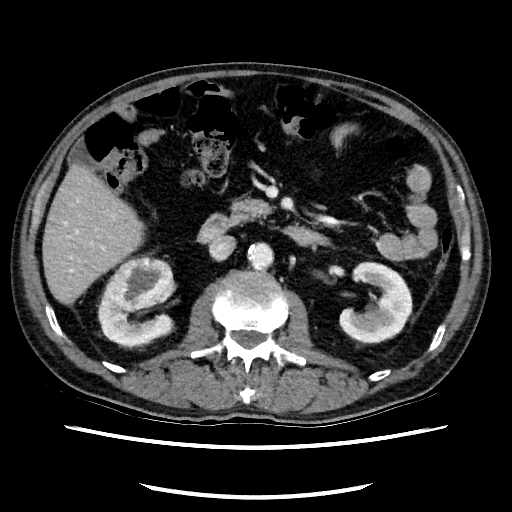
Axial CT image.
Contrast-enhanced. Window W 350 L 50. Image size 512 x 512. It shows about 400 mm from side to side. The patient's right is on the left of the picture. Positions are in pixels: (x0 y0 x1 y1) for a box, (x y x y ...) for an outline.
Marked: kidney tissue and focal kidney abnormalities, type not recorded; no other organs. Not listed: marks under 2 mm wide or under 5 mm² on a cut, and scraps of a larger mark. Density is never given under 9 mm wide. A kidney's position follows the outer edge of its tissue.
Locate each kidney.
Right kidney tissue: outline (139 258 150 258 153 260 161 261 168 266 174 275 174 289 172 294 166 301 148 304 139 310 132 312 128 316 128 319 131 323 143 323 147 320 153 319 156 316 166 315 173 320 174 327 172 331 167 335 154 339 147 344 137 346 124 346 115 343 106 337 102 331 99 318 99 310 106 286 109 283 111 277 126 262 131 260 137 260), cut through its middle third. Left kidney tissue: outline (362 262 375 262 376 264 387 266 388 268 396 271 402 276 411 293 411 314 408 317 406 323 404 324 401 332 395 335 394 337 382 340 381 342 360 342 359 340 352 338 350 335 344 332 339 323 339 317 343 310 352 308 358 314 365 314 366 312 375 310 378 307 380 298 383 296 382 289 376 287 373 284 360 282 353 276 353 269), cut through its middle third.
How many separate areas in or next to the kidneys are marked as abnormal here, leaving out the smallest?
One.
- The right kidney has a lesion of 3.4 x 2.1 cm, anterior part, outline (137 266 141 266 146 270 149 269 150 270 158 270 161 273 159 279 152 289 135 297 134 298 135 299 126 300 125 294 128 290 127 288 128 285 126 283 126 280 131 275 132 269); attenuation near 25 HU, darker than the nearby kidney tissue (about 140 HU).
No focal abnormality is marked in the left kidney on this image.